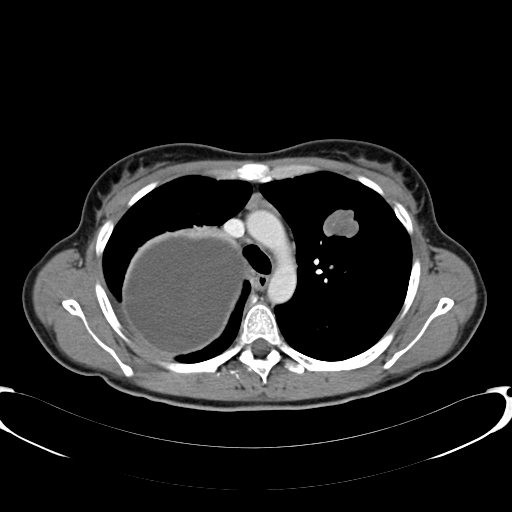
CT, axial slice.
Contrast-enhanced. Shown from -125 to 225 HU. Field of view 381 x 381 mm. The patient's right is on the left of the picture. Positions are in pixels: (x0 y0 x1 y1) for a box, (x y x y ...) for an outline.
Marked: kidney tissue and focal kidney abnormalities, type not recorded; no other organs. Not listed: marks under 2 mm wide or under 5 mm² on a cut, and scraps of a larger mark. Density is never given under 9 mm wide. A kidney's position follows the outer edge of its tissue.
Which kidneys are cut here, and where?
No kidney is on this slice, which lies roughly 17 cm above the level of the kidneys.
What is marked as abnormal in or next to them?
None.